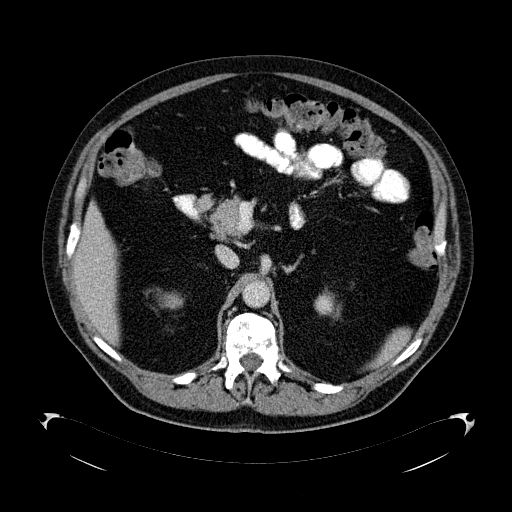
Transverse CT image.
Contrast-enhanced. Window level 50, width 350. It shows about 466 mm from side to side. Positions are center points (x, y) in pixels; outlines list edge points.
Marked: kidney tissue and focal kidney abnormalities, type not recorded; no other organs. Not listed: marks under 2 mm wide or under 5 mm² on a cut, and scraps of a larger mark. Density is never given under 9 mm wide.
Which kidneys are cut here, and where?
Right kidney tissue: outline (164, 294) (174, 294) (182, 298) (183, 304) (181, 306) (173, 308) (169, 308) (159, 304) (158, 301) (160, 299) (160, 297). Left kidney tissue: outline (323, 294) (331, 294) (335, 301) (334, 313) (330, 316) (321, 315) (315, 309) (316, 299).
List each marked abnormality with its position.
No focal lesion is recorded in either kidney on this cut.